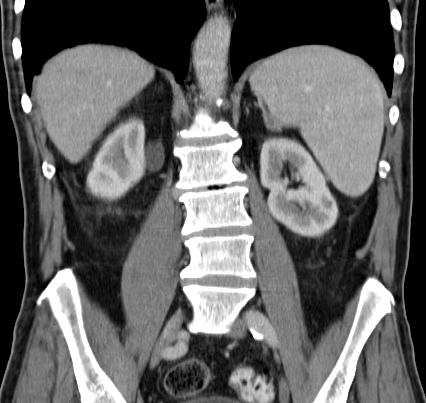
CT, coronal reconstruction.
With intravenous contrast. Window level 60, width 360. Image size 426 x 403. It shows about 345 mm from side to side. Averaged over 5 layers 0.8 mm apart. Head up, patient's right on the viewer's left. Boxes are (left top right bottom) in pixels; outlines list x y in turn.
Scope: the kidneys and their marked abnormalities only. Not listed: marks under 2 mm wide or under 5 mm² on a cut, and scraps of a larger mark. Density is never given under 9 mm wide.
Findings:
Right kidney tissue: (84 116 147 202). The left renal parenchyma is at (258 136 340 240).
Focal abnormality of the right kidney, medial part, 26 x 17 mm, at (144 140 165 173); average density 10 HU, close to water in density. Focal abnormality of the left kidney, at (328 200 333 206); under 5 mm on this cut.